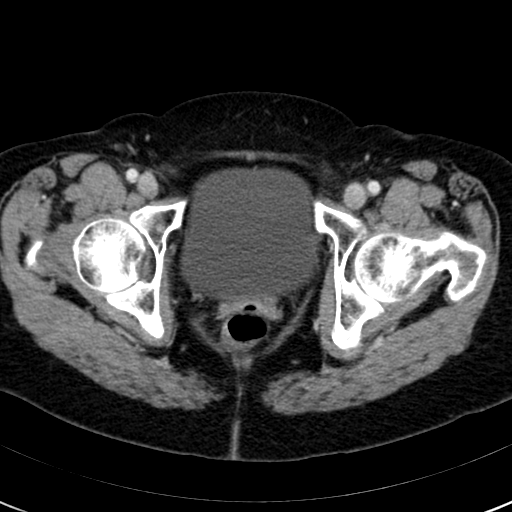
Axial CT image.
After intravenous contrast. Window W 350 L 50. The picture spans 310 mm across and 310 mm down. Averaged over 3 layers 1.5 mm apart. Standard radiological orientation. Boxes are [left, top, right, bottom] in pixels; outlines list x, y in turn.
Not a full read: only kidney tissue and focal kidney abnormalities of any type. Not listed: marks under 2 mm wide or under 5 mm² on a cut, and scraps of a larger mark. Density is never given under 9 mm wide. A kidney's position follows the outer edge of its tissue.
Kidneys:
No kidney is on this slice, which lies roughly 21 cm below the level of the kidneys.